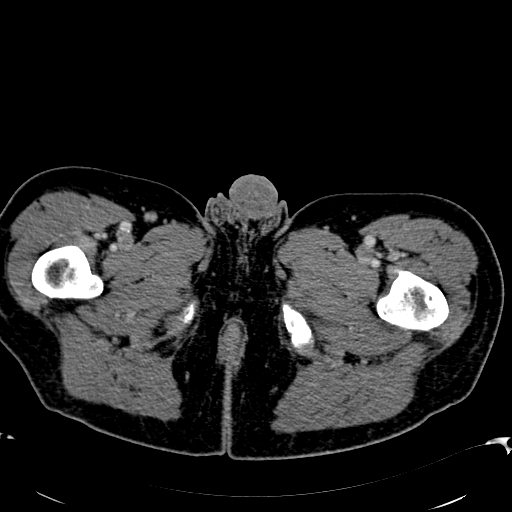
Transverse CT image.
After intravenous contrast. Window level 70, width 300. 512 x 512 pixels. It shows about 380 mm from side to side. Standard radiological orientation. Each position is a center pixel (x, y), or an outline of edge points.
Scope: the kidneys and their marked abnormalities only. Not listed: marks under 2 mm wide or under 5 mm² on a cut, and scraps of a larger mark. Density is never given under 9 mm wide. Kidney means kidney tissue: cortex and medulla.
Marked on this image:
This slice is roughly 18 cm below the level of the kidneys and shows no kidney.